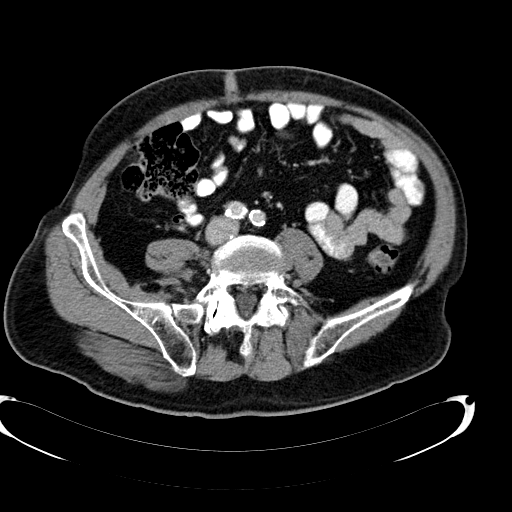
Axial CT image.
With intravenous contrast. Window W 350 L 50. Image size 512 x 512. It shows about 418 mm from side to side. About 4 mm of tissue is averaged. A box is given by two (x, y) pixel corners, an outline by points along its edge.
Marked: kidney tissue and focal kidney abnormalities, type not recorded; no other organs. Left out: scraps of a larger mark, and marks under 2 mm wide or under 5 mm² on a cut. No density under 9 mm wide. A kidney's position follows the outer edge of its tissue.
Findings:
No kidney is on this slice, which lies about 4 cm below the level of the kidneys.